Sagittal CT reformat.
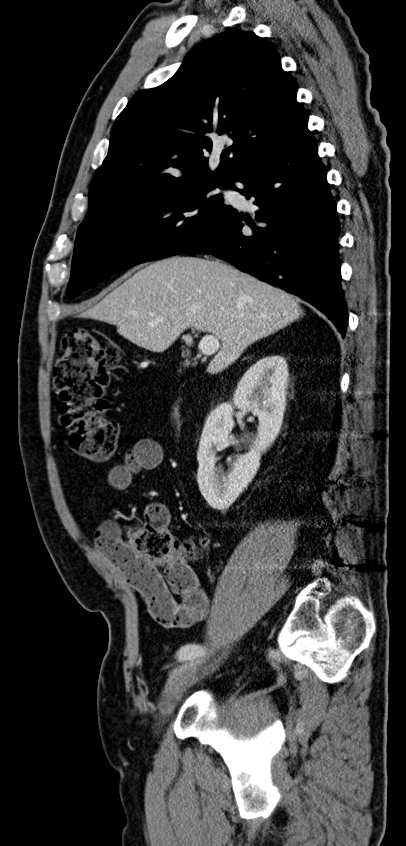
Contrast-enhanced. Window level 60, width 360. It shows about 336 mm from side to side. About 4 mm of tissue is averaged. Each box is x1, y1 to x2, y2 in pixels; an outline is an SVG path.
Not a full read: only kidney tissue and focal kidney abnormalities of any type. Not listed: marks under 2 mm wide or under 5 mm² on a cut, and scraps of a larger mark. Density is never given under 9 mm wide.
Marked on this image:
Right kidney x1=195 y1=352 x2=291 y2=513.
No focal abnormality is marked in the right kidney on this image.